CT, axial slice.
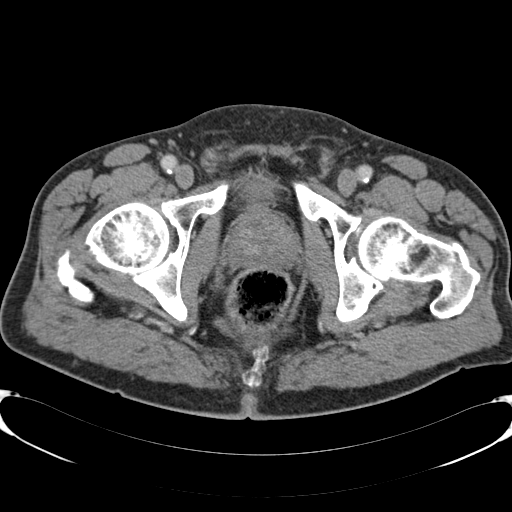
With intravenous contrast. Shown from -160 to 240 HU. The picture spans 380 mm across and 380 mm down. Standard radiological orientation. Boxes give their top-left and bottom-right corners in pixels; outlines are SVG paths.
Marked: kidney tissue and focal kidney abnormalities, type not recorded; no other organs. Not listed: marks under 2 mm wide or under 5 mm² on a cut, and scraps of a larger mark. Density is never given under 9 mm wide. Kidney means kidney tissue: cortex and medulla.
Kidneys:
The slice lies below the level of the kidneys, by roughly 18 cm; no kidney tissue is cut.